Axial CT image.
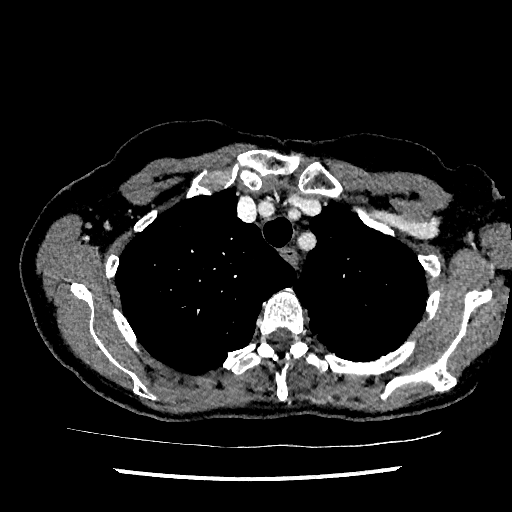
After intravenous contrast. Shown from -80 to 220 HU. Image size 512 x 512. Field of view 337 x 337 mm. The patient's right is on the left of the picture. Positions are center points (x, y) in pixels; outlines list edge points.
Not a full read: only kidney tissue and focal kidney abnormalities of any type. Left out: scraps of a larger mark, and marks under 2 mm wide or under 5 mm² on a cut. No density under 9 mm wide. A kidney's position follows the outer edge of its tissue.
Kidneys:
This slice is about 23 cm above the level of the kidneys and shows no kidney.